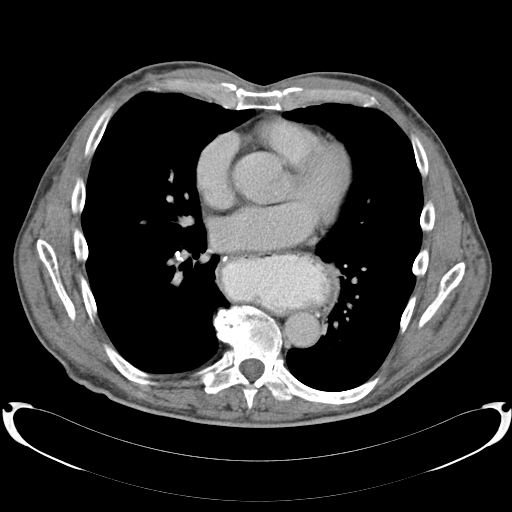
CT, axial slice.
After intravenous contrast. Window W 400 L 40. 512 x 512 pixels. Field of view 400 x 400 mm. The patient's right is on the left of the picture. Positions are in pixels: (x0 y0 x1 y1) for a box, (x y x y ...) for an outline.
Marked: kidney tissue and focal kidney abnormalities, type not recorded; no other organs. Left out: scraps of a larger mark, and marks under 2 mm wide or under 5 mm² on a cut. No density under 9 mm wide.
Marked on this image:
No kidney is on this slice, which lies roughly 6 cm above the level of the kidneys.